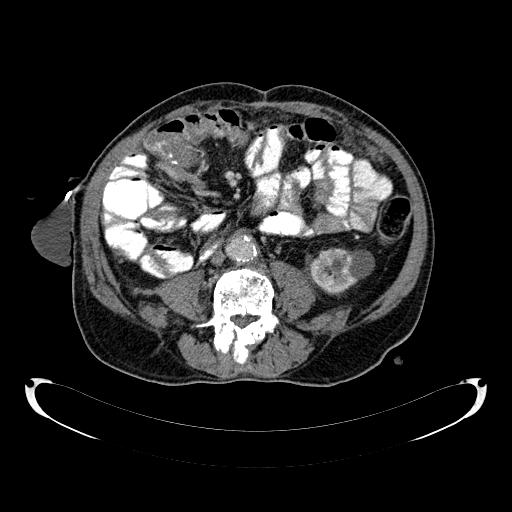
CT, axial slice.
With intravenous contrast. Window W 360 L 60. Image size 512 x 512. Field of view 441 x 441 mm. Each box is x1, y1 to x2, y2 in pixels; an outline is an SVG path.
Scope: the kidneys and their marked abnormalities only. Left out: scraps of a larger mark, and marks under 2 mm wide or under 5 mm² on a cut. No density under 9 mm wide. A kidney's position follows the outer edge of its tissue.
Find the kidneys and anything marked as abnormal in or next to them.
No right kidney on this image. Left kidney tissue: outline M332 247H339L349 251V255L351 258L349 265L350 275L359 280L352 288L343 293L335 295L327 294L319 289L316 286L310 271L311 263L316 256L320 252Z, at the level of its lower pole.
| Finding and side | Description | Size on this cut | Attenuation | Position |
|---|---|---|---|---|
| focal abnormality, left kidney | medial part | 1.6 x 0.7 cm | - | x1=303 y1=254 x2=313 y2=275 |
| focal abnormality, left kidney | - | 1.1 x 0.9 cm | mean about 5 HU, near water density | x1=331 y1=258 x2=344 y2=273 |
| focal abnormality, left kidney | lateral part | 2.7 x 2.6 cm | attenuation near 15 HU, close to water in density | x1=348 y1=249 x2=376 y2=281 |